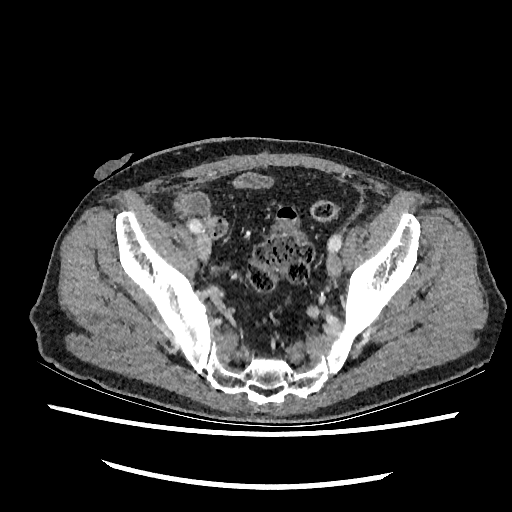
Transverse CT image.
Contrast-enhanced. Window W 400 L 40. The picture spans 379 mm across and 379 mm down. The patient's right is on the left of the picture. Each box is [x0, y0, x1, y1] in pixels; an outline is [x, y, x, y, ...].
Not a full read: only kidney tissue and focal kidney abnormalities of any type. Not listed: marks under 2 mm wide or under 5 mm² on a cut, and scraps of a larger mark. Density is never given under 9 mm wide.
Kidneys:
This slice is about 13 cm below the level of the kidneys and shows no kidney.